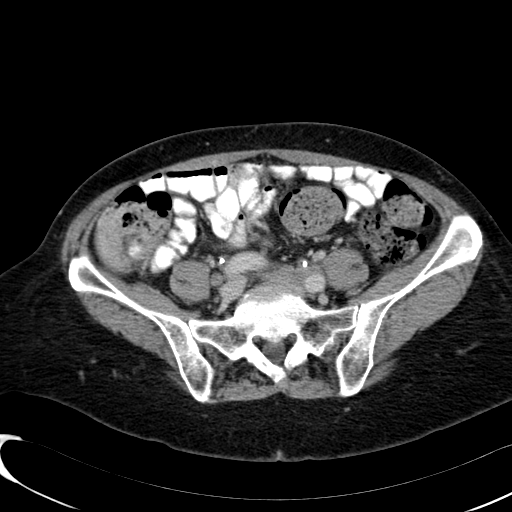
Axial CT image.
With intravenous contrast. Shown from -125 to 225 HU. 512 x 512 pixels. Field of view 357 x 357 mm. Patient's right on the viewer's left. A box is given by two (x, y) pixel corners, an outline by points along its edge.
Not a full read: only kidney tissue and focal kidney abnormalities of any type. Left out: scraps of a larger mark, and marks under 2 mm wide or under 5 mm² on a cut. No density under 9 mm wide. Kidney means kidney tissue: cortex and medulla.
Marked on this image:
The slice lies below the level of the kidneys, by about 6 cm; no kidney tissue is cut.